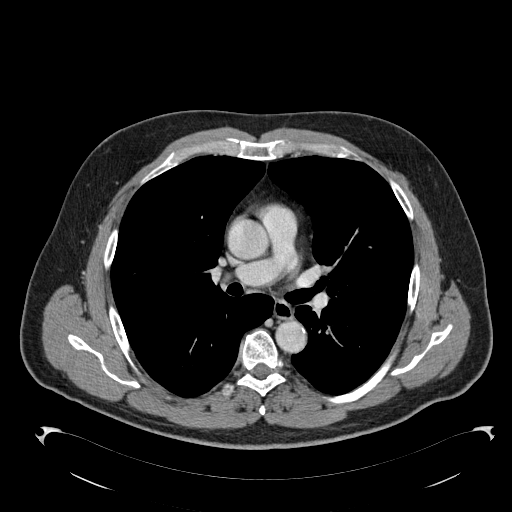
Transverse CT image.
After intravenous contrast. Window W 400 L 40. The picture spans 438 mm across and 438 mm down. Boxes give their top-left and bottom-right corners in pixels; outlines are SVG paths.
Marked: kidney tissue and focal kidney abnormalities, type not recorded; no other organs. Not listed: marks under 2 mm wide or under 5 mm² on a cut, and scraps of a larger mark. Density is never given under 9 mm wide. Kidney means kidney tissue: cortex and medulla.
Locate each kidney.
No kidney is on this slice, which lies roughly 16 cm above the level of the kidneys.
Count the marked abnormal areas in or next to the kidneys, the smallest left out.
None.